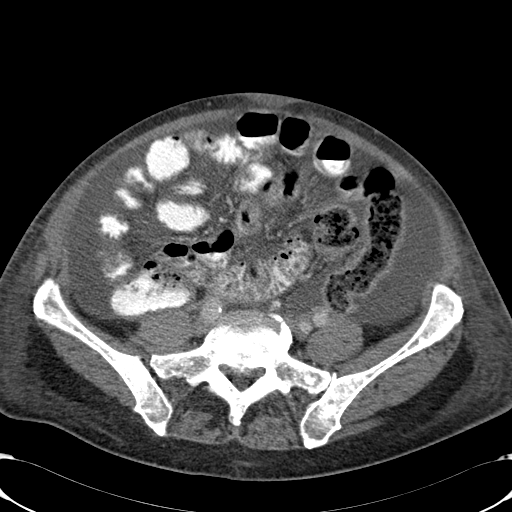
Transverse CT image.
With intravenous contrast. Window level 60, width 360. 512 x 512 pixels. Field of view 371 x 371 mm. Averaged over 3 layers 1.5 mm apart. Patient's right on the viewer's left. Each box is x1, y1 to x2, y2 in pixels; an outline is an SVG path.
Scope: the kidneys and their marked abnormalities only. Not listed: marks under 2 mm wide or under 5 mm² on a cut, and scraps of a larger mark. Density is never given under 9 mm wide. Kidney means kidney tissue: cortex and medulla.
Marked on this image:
No kidney is on this slice, which lies roughly 4 cm below the level of the kidneys.